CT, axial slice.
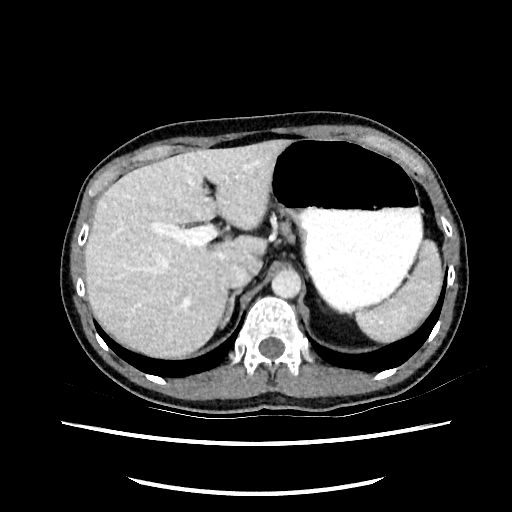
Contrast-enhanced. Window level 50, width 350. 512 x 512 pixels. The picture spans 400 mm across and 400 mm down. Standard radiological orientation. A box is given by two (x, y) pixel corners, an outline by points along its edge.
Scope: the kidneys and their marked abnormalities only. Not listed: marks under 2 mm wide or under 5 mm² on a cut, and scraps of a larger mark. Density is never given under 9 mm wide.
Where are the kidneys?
The slice lies above the level of the kidneys, by less than 3 cm; no kidney tissue is cut.
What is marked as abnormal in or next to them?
None.